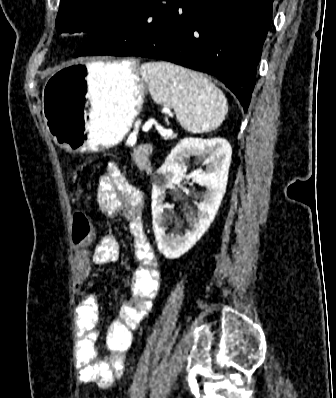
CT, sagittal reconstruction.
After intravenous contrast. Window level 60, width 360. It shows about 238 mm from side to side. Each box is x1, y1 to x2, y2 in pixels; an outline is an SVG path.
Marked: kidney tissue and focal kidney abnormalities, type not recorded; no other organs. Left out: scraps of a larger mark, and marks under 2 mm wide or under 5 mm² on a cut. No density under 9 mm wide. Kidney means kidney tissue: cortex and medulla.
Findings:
Left kidney tissue: outline M188 138L226 139L233 148V154L231 165L228 171V180L226 184L225 194L219 204L212 223L203 236L188 251L172 259L166 257L161 252L153 229L152 184L161 186L165 183L166 178L163 175L157 173L159 168L163 165L173 149L182 140Z.
The left kidney has a focal lesion of 11 mm, anterior mid portion, at x1=149 y1=172 x2=167 y2=187; mean about 20 HU, close to water in density.